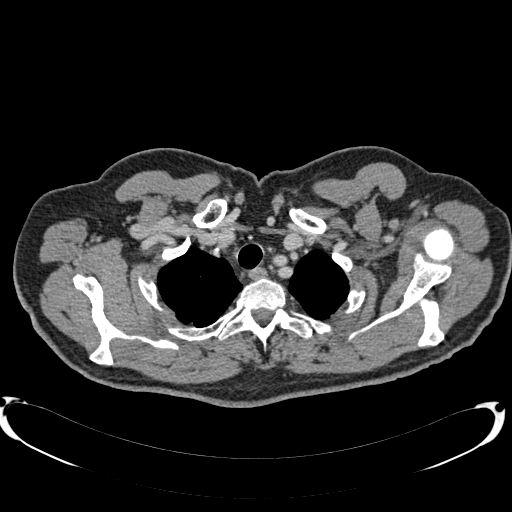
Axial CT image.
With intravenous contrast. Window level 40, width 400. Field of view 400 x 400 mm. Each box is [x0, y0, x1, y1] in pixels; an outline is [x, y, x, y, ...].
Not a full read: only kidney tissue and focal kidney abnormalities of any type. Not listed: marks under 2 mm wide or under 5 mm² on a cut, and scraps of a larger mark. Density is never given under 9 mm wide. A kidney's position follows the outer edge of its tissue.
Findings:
No kidney is on this slice, which lies about 21 cm above the level of the kidneys.